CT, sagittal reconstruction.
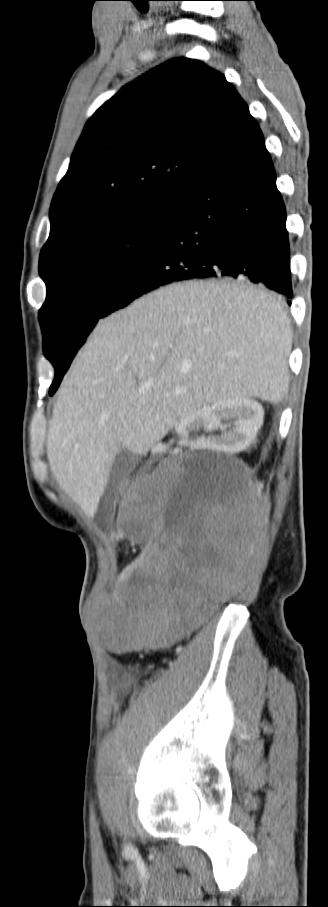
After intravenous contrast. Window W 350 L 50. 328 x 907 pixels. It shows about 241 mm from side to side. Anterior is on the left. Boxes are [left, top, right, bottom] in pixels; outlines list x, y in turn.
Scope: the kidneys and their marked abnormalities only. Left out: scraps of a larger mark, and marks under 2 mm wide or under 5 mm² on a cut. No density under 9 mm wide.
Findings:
Right kidney tissue: [175, 397, 266, 453].
No focal abnormality is marked in the right kidney on this image.